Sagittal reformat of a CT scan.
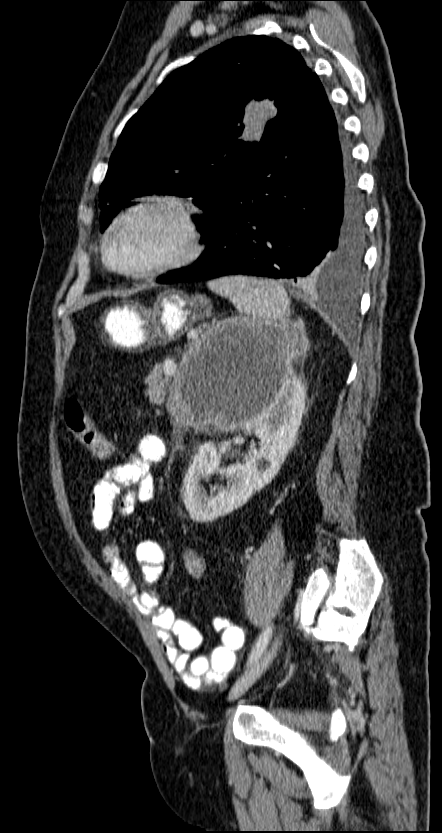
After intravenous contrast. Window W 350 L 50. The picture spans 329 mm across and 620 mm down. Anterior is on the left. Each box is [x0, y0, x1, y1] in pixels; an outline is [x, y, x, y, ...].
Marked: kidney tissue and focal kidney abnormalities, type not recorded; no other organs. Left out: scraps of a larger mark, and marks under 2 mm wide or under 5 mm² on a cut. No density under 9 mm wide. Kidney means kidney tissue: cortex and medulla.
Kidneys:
Left kidney tissue: outline [290, 377, 298, 377, 302, 379, 302, 382, 306, 386, 306, 407, 304, 409, 302, 423, 300, 425, 295, 443, 288, 453, 279, 471, 276, 473, 274, 479, 268, 484, 266, 484, 259, 492, 256, 492, 245, 504, 226, 516, 222, 516, 209, 524, 200, 524, 192, 520, 182, 500, 183, 480, 194, 456, 202, 444, 213, 444, 214, 448, 220, 456, 220, 464, 224, 468, 227, 468, 235, 464, 244, 464, 247, 462, 249, 458, 252, 456, 252, 454, 255, 453, 260, 446, 260, 441, 252, 428, 248, 426, 248, 422, 251, 421, 266, 408, 278, 390, 281, 388, 284, 379, 288, 379].
- Mass next to the left kidney, 118 x 74 mm, outline [235, 316, 251, 316, 254, 318, 262, 318, 268, 321, 274, 318, 289, 318, 301, 325, 303, 334, 306, 339, 297, 357, 290, 366, 275, 397, 266, 409, 252, 421, 246, 423, 239, 429, 227, 431, 236, 433, 204, 433, 202, 431, 194, 431, 191, 427, 181, 427, 179, 425, 176, 425, 176, 420, 169, 412, 169, 405, 173, 389, 180, 372, 181, 365, 187, 353, 190, 350, 195, 339, 198, 339, 211, 325, 226, 318, 232, 318]; more likely arising from the adrenal gland than from the kidney; mean about 30 HU, darker than the nearby kidney tissue (about 90 HU).
- 11 x 10 mm focal lesion of the left kidney, posterior part, at [256, 457, 271, 473]; mean about 0 HU, hypodense to the adjacent parenchyma (125 HU).